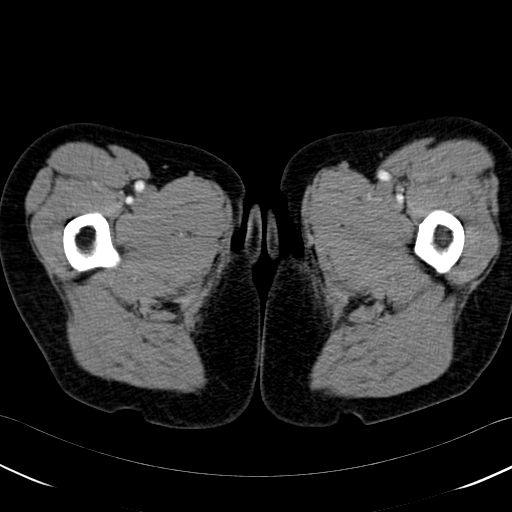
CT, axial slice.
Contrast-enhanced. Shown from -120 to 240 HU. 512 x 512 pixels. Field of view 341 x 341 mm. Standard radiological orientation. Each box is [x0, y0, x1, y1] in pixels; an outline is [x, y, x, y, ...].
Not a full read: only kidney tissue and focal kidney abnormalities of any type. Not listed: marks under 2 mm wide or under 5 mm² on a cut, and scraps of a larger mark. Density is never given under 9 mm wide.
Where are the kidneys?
The slice lies below the level of the kidneys, by roughly 26 cm; no kidney tissue is cut.
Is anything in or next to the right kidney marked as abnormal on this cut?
No.
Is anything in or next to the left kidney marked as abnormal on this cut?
No.